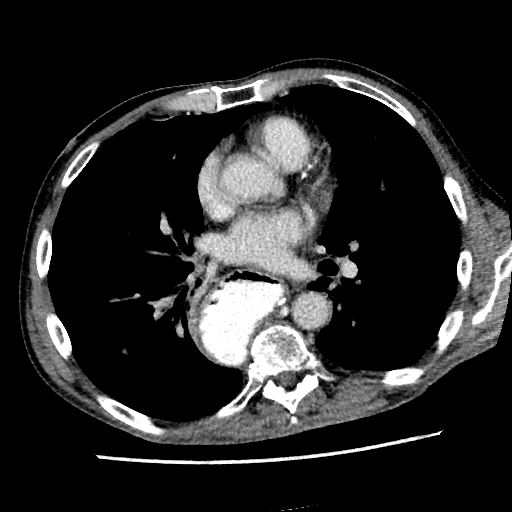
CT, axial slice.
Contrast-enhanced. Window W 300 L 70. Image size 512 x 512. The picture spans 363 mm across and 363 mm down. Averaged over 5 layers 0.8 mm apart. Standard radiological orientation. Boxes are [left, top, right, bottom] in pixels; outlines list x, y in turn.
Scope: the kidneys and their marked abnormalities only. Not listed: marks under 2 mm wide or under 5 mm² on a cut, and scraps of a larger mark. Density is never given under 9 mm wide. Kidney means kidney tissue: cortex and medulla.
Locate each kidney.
No kidney is on this slice, which lies roughly 8 cm above the level of the kidneys.
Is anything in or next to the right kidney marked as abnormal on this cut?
No.
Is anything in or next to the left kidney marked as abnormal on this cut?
No.